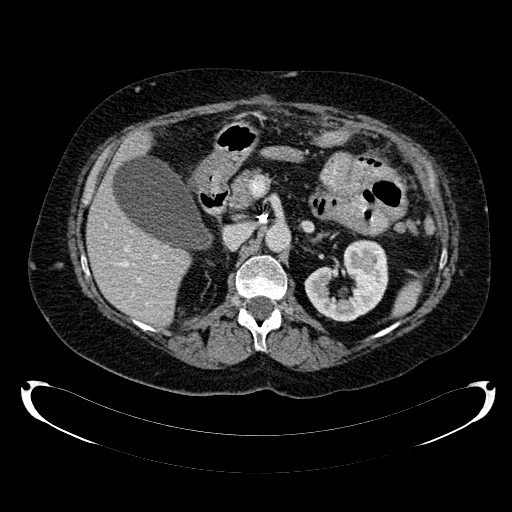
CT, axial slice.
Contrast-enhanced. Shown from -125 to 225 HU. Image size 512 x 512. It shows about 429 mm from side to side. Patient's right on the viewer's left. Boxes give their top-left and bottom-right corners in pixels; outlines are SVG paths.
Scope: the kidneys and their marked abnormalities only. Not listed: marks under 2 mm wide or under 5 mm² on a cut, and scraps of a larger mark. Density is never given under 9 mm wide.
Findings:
The right renal fossa holds no kidney. Left kidney tissue: outline M358 241L375 242L383 248L385 257L387 258L388 283L385 287L381 301L374 308L352 321L333 320L330 317L321 314L314 307V305L309 300L304 284L311 273L320 269L321 267H332L333 274L331 282L328 285L329 295L334 297L338 301L349 300L353 295V290L357 287V284L356 281L347 273L345 269L344 254L346 248L351 243Z.
Area marked in the left renal sinus, at x1=334 y1=281 x2=350 y2=298; lesion or part of the collecting system, not told apart; marked on only a few slices.